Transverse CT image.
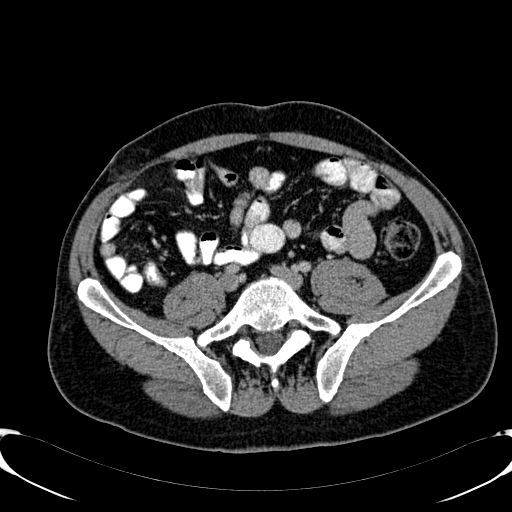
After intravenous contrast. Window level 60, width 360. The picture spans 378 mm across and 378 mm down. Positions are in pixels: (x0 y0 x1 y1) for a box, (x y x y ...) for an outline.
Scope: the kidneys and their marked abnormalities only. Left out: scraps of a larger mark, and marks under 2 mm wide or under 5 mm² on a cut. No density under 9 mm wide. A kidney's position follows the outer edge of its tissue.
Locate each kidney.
The slice lies below the level of the kidney, by roughly 3 cm; no kidney tissue is cut.
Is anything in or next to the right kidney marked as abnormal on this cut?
No.
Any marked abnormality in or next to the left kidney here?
No.